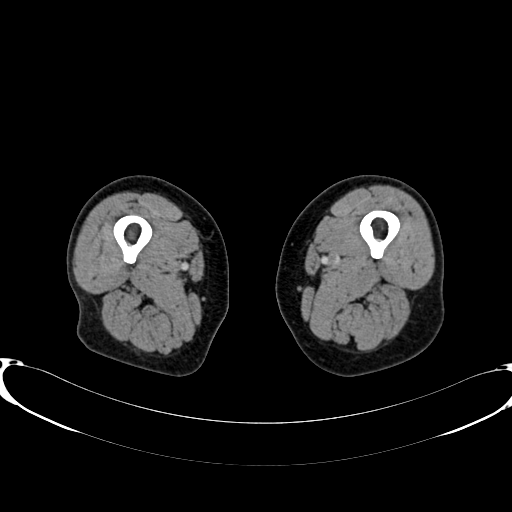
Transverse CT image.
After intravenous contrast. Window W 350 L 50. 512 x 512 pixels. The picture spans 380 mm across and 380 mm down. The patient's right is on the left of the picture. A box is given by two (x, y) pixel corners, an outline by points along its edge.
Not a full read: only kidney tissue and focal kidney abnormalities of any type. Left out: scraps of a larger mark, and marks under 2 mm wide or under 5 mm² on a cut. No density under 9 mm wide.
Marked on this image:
The slice lies below the level of the kidneys, by roughly 37 cm; no kidney tissue is cut.